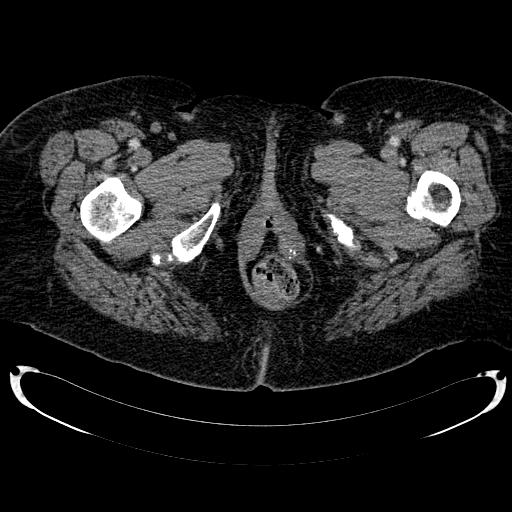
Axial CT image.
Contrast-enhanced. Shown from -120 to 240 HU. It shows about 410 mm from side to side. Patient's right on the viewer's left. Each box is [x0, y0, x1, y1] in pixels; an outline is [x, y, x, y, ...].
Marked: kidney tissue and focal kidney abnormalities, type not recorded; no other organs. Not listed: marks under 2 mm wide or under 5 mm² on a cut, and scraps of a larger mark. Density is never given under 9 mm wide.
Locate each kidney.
This slice is roughly 22 cm below the level of the kidney and shows no kidney.
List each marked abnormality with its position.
None.